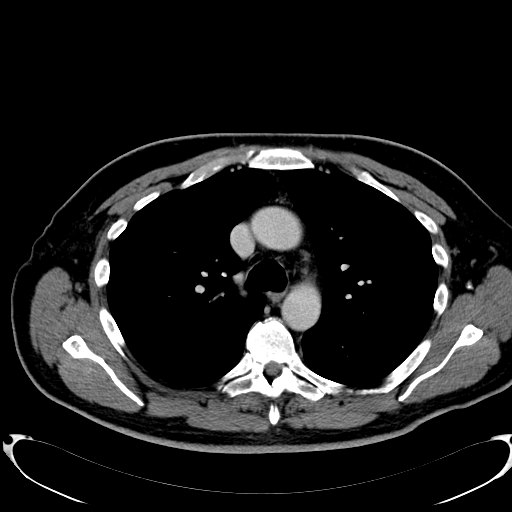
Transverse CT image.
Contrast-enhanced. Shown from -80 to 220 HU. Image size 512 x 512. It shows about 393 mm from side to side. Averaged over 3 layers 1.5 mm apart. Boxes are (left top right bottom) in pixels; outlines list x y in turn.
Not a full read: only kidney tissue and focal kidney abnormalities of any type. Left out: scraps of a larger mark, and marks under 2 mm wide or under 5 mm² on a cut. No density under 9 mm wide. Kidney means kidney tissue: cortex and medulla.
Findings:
This slice is about 21 cm above the level of the kidneys and shows no kidney.